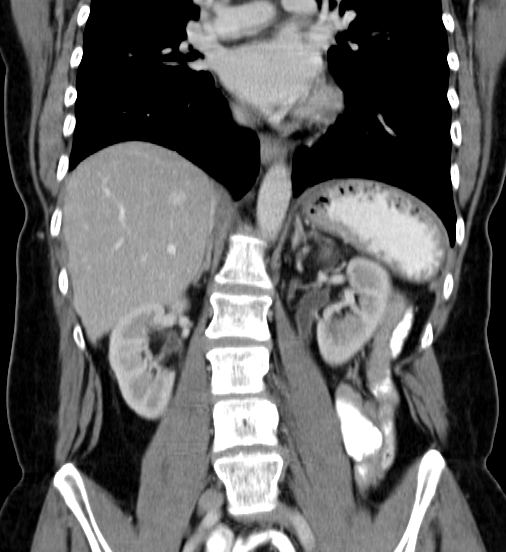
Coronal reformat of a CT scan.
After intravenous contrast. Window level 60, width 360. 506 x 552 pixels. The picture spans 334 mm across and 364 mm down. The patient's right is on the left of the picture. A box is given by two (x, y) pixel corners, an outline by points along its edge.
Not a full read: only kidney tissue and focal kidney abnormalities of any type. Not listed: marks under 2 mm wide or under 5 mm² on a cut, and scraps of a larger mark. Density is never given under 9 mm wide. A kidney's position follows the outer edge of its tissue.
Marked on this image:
Right kidney tissue: (106, 295)-(190, 422). Left kidney tissue: (315, 254)-(392, 367).
No focal abnormality is recorded in either kidney on this cut.